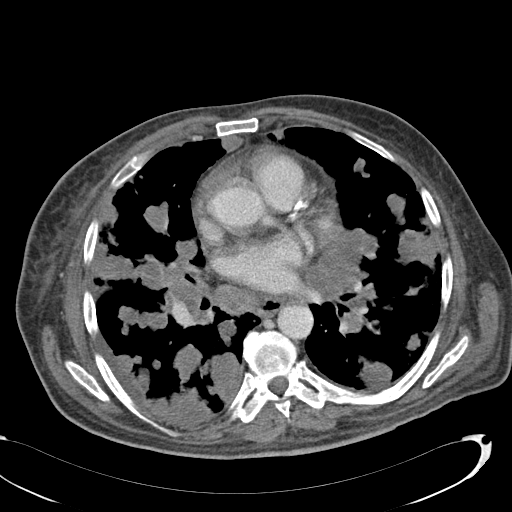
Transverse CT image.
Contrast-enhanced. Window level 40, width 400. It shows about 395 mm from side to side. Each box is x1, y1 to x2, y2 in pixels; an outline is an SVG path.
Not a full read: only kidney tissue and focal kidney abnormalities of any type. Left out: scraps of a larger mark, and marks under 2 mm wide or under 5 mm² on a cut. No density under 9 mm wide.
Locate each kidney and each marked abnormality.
This slice is roughly 11 cm above the level of the kidneys and shows no kidney.